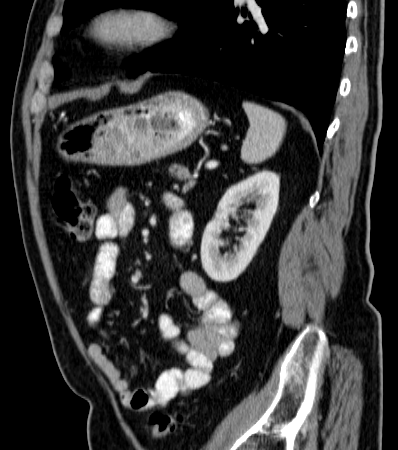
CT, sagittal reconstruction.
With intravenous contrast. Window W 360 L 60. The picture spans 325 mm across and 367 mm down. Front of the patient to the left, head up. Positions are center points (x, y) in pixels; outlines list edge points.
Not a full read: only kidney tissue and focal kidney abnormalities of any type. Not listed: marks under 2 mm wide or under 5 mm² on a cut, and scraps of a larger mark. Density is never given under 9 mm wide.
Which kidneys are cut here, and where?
Left kidney tissue: outline (264, 170) (274, 171) (276, 174) (279, 175) (279, 202) (274, 218) (271, 221) (269, 230) (256, 250) (253, 259) (250, 261) (248, 266) (237, 278) (233, 281) (229, 281) (226, 283) (218, 283) (216, 281) (213, 281) (205, 272) (201, 262) (200, 249) (205, 227) (214, 217) (221, 198) (231, 186) (259, 171).
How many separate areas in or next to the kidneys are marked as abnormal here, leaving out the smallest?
None.
No focal abnormality is marked in the left kidney on this image.